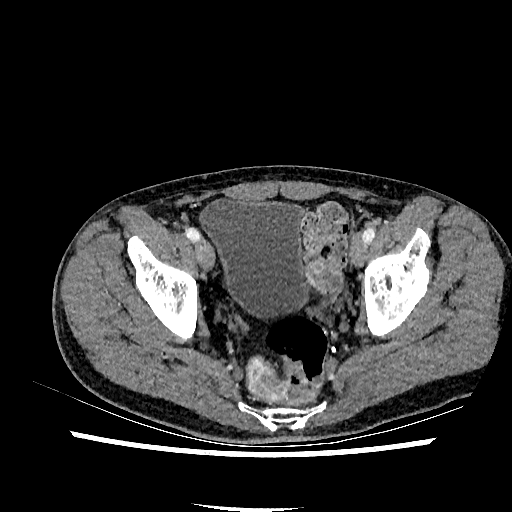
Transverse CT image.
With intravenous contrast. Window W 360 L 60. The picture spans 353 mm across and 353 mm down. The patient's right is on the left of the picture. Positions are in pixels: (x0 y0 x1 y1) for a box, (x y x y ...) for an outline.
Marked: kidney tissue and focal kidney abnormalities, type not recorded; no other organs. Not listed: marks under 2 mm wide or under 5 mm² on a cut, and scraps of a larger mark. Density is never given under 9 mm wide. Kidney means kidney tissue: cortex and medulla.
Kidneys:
The slice lies below the level of the kidneys, by roughly 15 cm; no kidney tissue is cut.